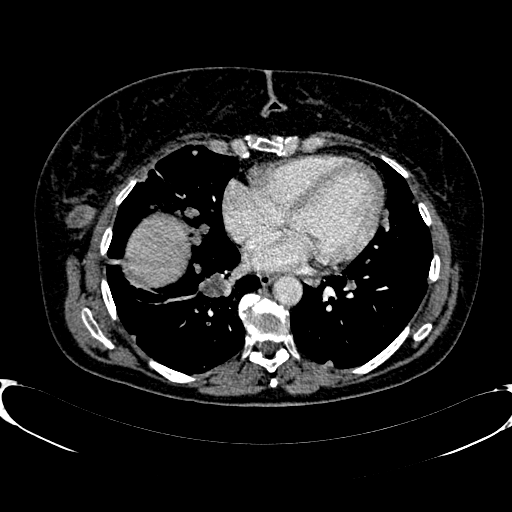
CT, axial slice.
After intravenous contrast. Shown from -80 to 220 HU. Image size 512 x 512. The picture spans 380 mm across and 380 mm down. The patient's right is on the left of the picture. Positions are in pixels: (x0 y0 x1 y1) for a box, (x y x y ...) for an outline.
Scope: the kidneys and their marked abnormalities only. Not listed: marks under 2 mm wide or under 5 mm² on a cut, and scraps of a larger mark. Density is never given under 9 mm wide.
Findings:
This slice is about 7 cm above the level of the kidneys and shows no kidney.